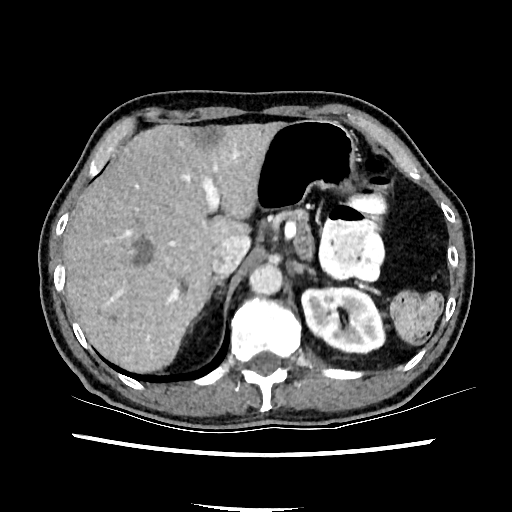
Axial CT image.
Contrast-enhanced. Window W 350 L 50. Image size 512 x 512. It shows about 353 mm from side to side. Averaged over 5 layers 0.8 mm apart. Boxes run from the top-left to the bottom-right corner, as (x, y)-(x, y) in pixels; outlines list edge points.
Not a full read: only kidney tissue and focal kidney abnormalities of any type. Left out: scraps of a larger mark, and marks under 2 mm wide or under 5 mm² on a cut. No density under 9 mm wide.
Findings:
This cut lies at the very end of the right kidney. Left kidney (300, 285)-(386, 355).
The left kidney shows no marked focal abnormality here.